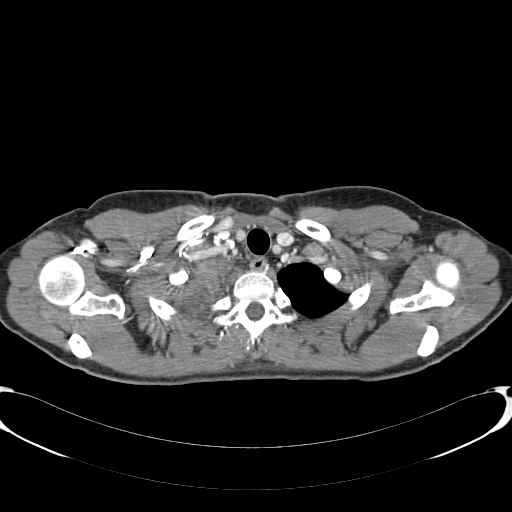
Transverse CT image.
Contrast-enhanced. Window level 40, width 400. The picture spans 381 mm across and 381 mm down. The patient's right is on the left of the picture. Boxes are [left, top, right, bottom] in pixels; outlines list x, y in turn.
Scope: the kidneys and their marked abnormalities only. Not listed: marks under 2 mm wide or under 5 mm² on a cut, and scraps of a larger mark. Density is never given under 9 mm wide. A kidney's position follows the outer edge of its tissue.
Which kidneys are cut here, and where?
This slice is roughly 24 cm above the level of the kidneys and shows no kidney.
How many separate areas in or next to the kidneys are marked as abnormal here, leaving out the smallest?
None.